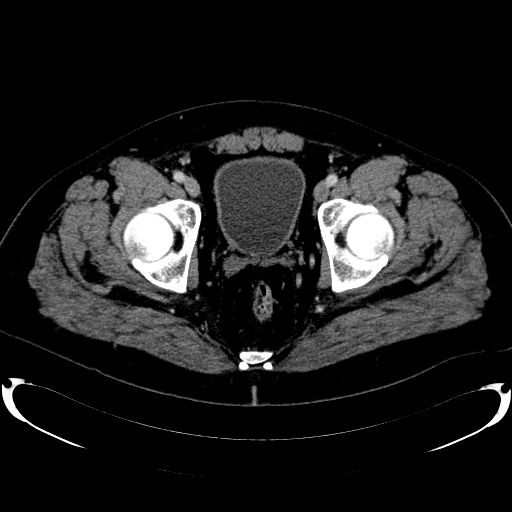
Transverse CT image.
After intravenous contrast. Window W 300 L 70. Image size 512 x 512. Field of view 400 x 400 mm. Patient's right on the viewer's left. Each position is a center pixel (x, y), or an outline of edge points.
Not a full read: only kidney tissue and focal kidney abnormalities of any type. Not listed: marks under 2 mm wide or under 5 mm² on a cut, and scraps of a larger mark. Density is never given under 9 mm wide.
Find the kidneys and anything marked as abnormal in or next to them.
The slice lies below the level of the kidneys, by roughly 18 cm; no kidney tissue is cut.